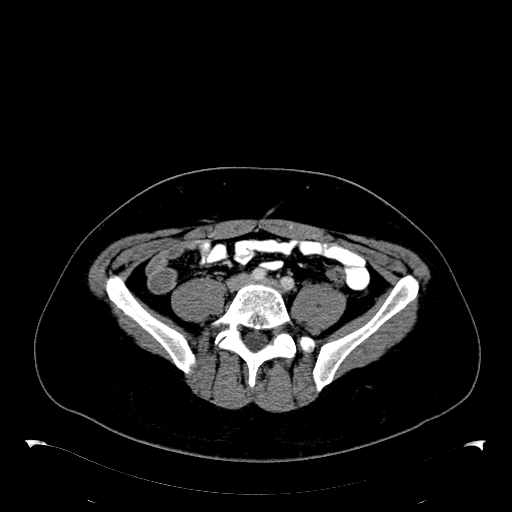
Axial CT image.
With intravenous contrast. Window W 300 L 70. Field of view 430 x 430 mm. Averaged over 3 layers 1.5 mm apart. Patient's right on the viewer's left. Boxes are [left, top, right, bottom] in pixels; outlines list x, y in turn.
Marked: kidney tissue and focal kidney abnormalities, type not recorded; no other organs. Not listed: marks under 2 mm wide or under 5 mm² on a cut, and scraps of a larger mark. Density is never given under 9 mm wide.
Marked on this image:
This slice is about 7 cm below the level of the kidneys and shows no kidney.